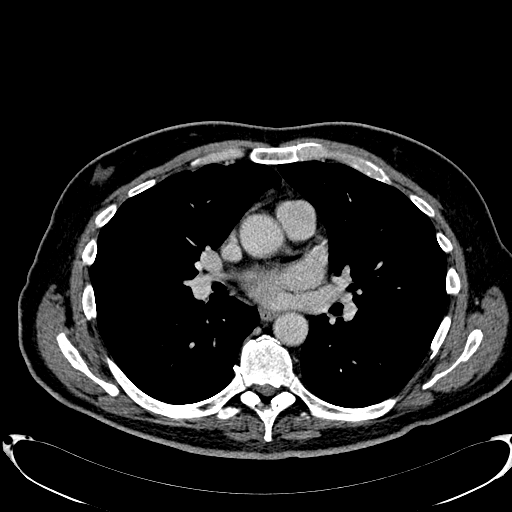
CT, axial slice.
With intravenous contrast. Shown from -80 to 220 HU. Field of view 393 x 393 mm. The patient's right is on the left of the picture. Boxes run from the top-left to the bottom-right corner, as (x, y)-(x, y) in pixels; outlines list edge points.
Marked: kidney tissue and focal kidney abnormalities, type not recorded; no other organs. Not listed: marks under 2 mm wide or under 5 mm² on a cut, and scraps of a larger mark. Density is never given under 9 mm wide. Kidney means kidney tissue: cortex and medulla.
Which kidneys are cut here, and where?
The slice lies above the level of the kidneys, by about 16 cm; no kidney tissue is cut.
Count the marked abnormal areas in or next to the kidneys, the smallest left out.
None.